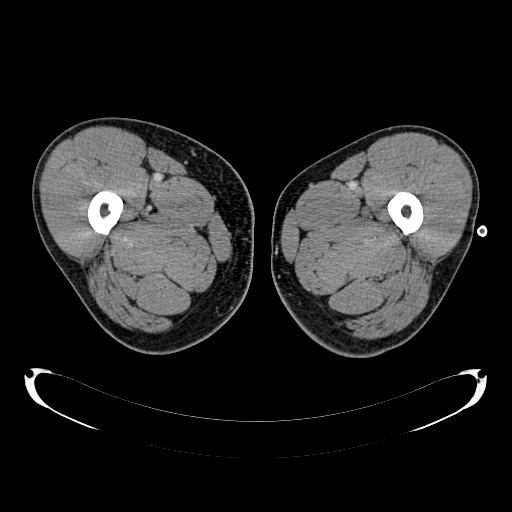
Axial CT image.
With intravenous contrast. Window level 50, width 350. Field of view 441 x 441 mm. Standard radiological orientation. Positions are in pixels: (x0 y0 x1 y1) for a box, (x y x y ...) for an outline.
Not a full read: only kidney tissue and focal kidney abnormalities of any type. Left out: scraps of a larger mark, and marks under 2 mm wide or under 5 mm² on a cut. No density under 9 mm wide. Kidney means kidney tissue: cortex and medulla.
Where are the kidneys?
No kidney is on this slice, which lies about 28 cm below the level of the kidneys.
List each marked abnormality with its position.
None.